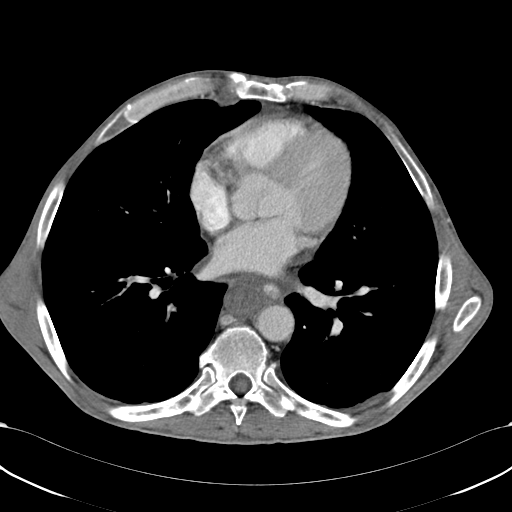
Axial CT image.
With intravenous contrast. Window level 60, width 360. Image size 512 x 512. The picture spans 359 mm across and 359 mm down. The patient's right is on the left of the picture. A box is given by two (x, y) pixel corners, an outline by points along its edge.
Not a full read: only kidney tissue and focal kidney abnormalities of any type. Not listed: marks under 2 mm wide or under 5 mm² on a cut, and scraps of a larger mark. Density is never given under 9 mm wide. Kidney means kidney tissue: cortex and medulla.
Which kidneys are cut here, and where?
This slice is roughly 15 cm above the level of the kidney and shows no kidney.
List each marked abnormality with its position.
None.